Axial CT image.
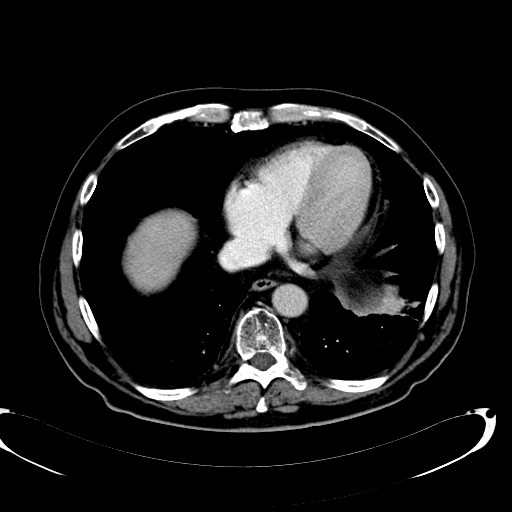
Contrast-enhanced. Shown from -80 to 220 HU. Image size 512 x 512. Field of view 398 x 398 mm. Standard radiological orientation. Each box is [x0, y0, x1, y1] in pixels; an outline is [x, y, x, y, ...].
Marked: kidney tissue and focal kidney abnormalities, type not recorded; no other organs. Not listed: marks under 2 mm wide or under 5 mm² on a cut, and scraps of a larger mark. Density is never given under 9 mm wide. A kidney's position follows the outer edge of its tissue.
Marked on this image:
The slice lies above the level of the kidneys, by roughly 8 cm; no kidney tissue is cut.